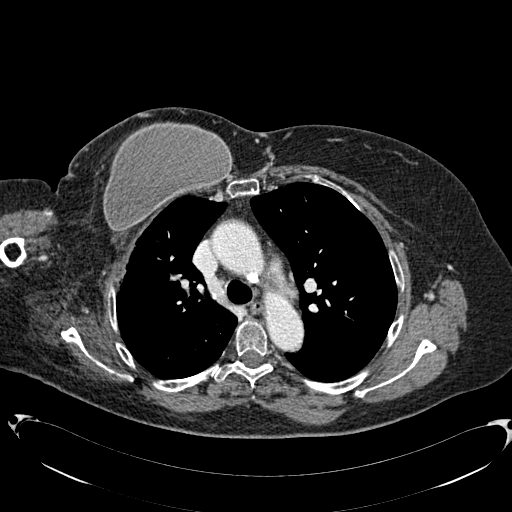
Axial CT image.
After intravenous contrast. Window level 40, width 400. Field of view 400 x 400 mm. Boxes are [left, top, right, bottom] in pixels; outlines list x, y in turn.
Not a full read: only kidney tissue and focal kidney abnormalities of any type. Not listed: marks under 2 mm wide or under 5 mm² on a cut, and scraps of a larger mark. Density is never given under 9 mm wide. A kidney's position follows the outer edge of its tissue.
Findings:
This slice is about 18 cm above the level of the kidneys and shows no kidney.